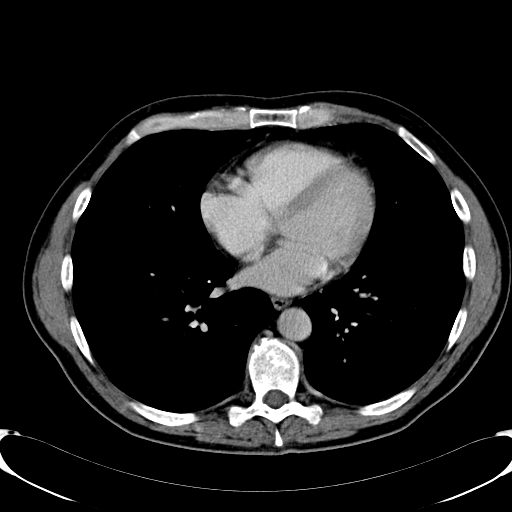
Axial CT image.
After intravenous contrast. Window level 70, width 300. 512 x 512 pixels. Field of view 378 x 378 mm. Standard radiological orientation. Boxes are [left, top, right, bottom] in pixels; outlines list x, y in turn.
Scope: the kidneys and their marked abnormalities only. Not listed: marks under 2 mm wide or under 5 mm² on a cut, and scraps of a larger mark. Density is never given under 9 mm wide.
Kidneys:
No kidney is on this slice, which lies about 11 cm above the level of the kidney.